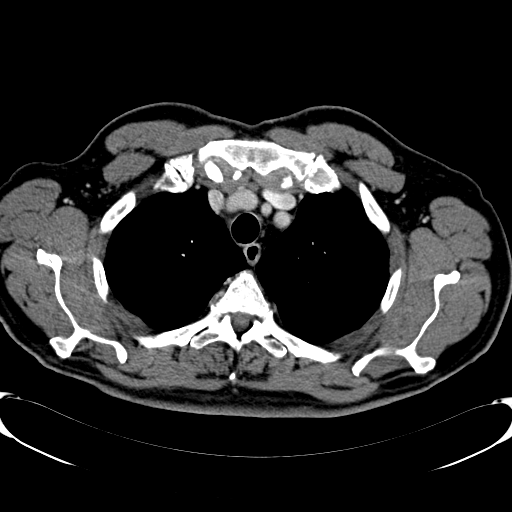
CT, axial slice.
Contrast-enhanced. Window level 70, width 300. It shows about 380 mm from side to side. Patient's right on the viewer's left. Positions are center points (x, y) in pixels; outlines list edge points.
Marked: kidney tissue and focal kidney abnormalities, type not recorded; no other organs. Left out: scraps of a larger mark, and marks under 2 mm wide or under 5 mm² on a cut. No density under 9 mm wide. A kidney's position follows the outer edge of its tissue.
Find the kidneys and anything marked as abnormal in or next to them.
The slice lies above the level of the kidneys, by roughly 24 cm; no kidney tissue is cut.